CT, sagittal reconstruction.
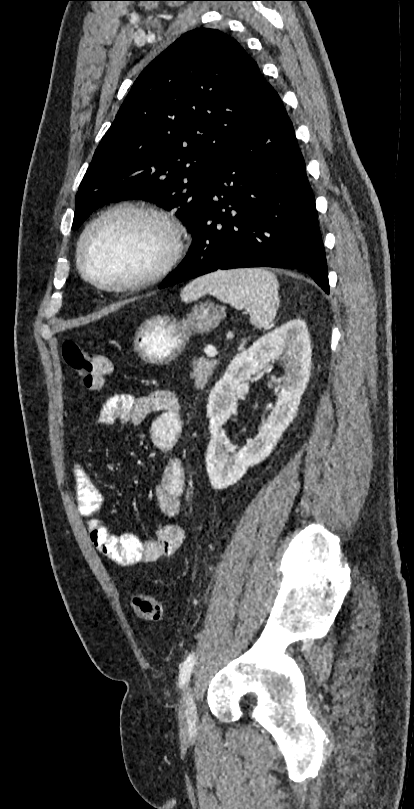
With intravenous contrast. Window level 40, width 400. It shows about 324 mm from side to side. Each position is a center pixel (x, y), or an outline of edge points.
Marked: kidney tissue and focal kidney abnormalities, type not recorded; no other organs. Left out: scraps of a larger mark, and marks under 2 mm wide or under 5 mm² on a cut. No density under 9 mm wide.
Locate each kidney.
Left kidney tissue: outline (291, 320) (304, 321) (311, 343) (311, 371) (305, 388) (300, 396) (300, 401) (296, 415) (265, 458) (260, 462) (248, 467) (231, 485) (222, 488) (215, 487) (210, 479) (210, 474) (207, 465) (208, 449) (212, 438) (220, 436) (228, 439) (228, 451) (231, 455) (235, 449) (246, 447) (249, 444) (249, 440) (255, 440) (268, 422) (278, 400) (278, 395) (281, 392) (283, 386) (282, 383) (273, 383) (271, 382) (271, 379) (282, 377) (287, 370) (283, 364) (276, 363) (272, 366) (269, 371) (257, 372) (240, 383) (236, 390) (235, 413) (229, 416) (226, 419) (227, 423) (222, 426) (212, 426) (210, 424) (212, 419) (210, 414) (207, 412) (207, 403) (209, 397) (220, 379) (232, 364) (233, 359) (235, 357) (245, 352) (264, 336).
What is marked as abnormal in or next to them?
The left kidney shows no marked abnormality here.